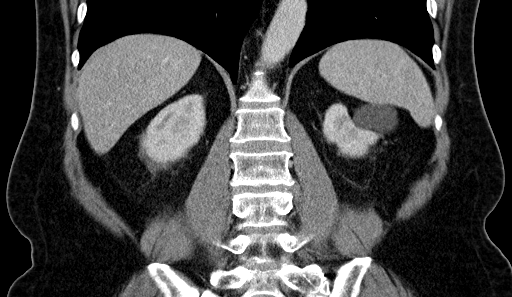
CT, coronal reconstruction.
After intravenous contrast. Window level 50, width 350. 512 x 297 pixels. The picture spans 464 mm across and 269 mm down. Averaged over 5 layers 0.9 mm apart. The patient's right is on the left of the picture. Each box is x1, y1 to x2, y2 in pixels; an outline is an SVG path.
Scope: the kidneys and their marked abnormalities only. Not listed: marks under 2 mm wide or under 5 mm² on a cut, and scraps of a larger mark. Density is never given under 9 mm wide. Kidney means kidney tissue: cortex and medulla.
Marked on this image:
Right kidney x1=139 y1=92 x2=209 y2=170. Left kidney tissue: outline M336 103H341L346 107L349 116L358 127L375 132L378 135L377 143L370 147L371 151L368 152L364 157H346L339 151L334 144L325 138L323 132V123L325 116L328 109Z.
| Finding and side | Description | Size on this cut | Attenuation | Position |
|---|---|---|---|---|
| focal lesion, left kidney | lateral part | 40 by 30 mm | mean about 0 HU, near water density | outline M370 103L376 104L390 103L393 105V109L396 111V124L391 131H385L382 135L377 133L378 131L376 130H365L355 125L353 120L356 111Z |
The right kidney shows no marked focal lesion here.